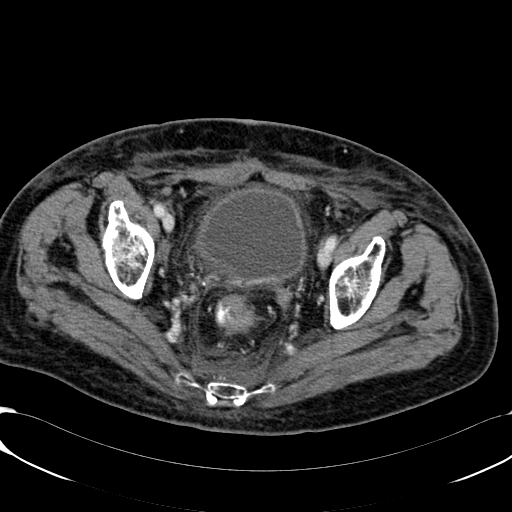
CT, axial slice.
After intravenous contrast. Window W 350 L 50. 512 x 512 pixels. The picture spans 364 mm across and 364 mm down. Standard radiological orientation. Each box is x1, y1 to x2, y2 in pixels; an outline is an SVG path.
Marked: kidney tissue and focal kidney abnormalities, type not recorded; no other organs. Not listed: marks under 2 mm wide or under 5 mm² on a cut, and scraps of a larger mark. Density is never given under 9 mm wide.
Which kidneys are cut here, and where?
The slice lies below the level of the kidneys, by roughly 12 cm; no kidney tissue is cut.
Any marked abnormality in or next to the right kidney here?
No.
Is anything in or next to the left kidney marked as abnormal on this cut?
No.